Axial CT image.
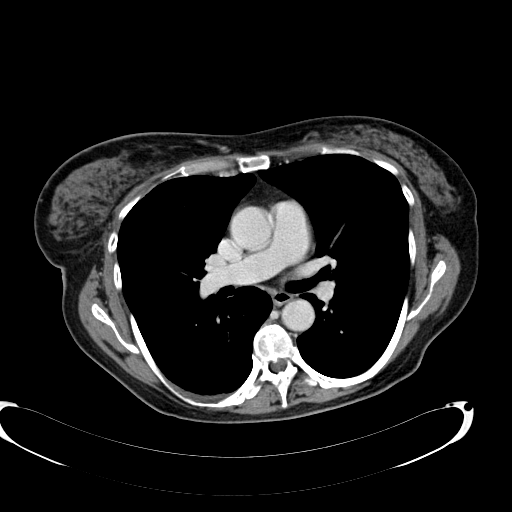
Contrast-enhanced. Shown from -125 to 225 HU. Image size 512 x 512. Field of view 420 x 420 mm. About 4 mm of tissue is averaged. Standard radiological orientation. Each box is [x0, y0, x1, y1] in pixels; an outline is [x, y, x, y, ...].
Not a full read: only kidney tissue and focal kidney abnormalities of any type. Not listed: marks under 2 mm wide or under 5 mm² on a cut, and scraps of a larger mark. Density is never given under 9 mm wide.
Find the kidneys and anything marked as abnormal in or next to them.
This slice is about 14 cm above the level of the kidneys and shows no kidney.